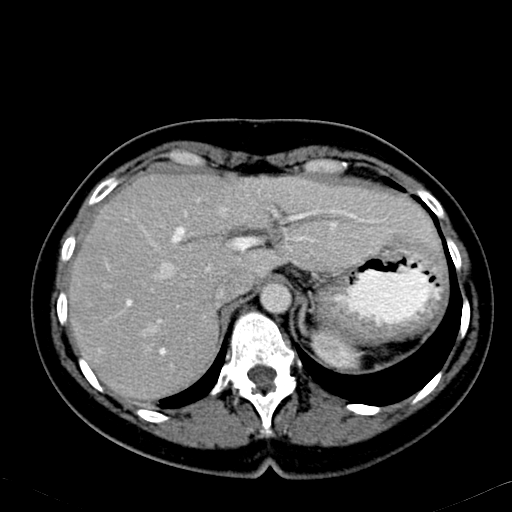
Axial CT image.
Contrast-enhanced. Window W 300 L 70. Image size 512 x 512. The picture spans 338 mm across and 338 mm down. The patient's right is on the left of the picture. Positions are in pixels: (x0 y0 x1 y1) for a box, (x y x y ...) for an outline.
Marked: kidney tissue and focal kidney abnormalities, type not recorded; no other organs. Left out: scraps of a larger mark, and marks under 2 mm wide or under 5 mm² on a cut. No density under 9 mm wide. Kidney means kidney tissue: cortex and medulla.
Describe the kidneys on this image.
No right kidney on this image. The left renal parenchyma is at (311 330 361 370); the slice crosses its upper third.
No focal abnormality is marked in the left kidney on this image.